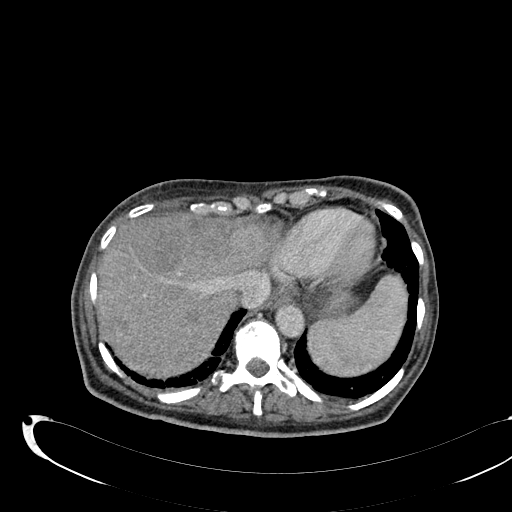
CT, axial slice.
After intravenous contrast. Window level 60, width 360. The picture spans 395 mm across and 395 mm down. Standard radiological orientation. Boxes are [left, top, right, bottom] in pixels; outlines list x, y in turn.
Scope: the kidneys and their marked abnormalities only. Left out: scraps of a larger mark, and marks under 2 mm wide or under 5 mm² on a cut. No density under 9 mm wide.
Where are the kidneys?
The slice lies above the level of the kidneys, by about 3 cm; no kidney tissue is cut.
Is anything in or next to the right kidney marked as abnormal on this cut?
No.
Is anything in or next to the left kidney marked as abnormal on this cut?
No.